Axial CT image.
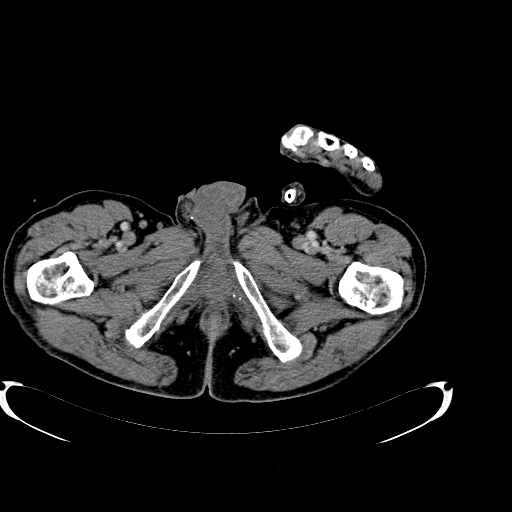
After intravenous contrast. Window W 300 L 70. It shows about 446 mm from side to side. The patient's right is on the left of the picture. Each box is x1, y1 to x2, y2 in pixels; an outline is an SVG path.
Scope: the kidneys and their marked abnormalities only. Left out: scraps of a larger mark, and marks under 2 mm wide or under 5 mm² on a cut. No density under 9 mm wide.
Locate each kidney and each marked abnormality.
No kidney is on this slice, which lies roughly 22 cm below the level of the kidneys.